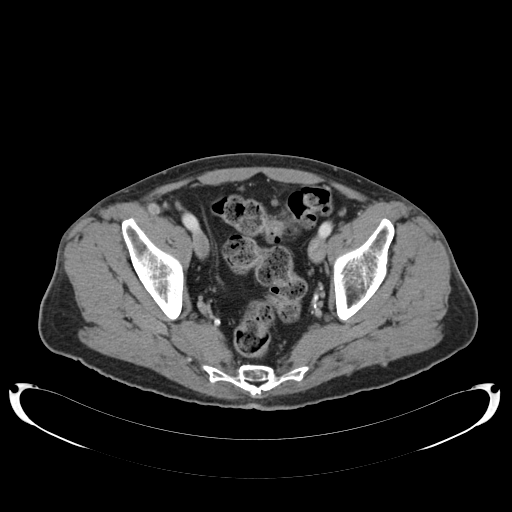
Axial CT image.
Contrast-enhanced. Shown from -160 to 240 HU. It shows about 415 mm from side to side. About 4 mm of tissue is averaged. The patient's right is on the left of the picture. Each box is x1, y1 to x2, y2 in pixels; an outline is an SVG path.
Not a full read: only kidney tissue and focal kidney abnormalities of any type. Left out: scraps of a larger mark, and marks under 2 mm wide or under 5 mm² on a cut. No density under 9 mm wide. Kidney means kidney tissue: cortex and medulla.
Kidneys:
The slice lies below the level of the kidneys, by about 14 cm; no kidney tissue is cut.